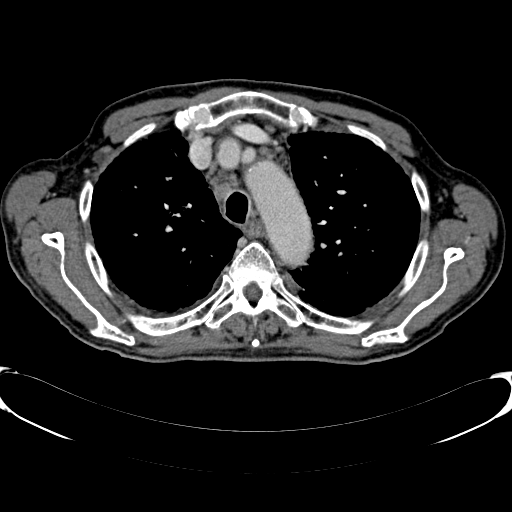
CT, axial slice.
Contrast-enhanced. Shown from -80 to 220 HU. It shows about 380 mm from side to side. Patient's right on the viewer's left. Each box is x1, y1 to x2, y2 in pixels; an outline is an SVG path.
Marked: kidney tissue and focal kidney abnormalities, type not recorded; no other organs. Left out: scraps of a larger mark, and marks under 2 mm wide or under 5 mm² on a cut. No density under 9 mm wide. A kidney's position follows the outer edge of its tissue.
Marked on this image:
This slice is roughly 20 cm above the level of the kidneys and shows no kidney.